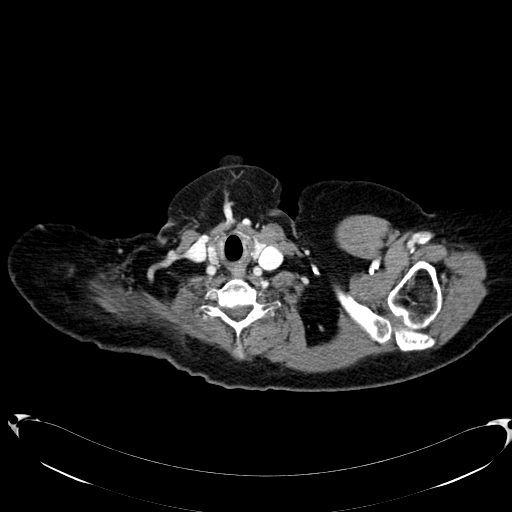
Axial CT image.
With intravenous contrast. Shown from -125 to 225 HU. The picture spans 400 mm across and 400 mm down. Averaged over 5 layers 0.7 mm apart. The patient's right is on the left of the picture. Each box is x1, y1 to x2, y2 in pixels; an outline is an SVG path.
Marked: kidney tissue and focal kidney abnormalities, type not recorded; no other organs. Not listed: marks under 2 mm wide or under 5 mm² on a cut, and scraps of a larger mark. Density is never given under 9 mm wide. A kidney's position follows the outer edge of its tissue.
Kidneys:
The slice lies above the level of the kidneys, by about 27 cm; no kidney tissue is cut.